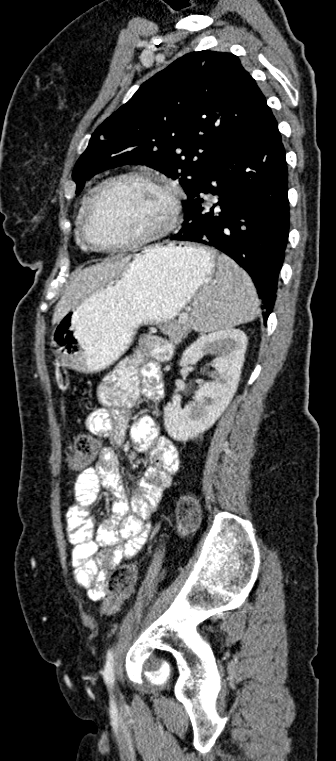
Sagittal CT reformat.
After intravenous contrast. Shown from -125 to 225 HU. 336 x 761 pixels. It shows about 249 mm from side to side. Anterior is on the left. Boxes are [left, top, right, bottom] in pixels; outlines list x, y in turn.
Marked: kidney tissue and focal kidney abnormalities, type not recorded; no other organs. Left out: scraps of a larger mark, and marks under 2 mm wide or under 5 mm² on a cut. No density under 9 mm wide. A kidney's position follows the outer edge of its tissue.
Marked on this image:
Left kidney tissue: [161, 327, 249, 443].
No lesion is recorded in the left kidney on this cut.